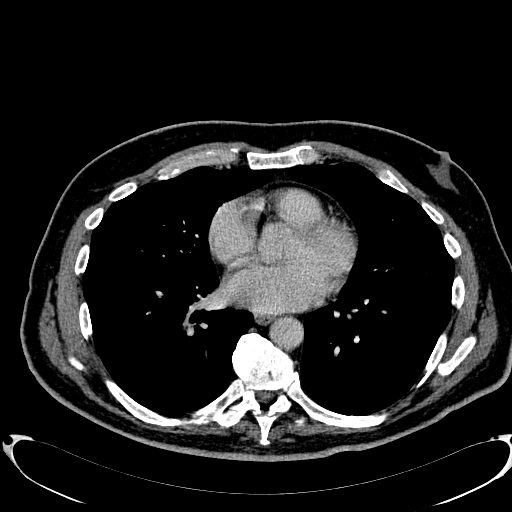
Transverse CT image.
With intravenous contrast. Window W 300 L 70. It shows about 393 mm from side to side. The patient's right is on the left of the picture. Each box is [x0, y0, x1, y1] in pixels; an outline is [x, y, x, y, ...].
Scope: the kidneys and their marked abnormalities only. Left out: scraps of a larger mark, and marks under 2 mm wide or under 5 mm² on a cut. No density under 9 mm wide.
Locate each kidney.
This slice is roughly 13 cm above the level of the kidneys and shows no kidney.
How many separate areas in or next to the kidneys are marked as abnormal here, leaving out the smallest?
None.